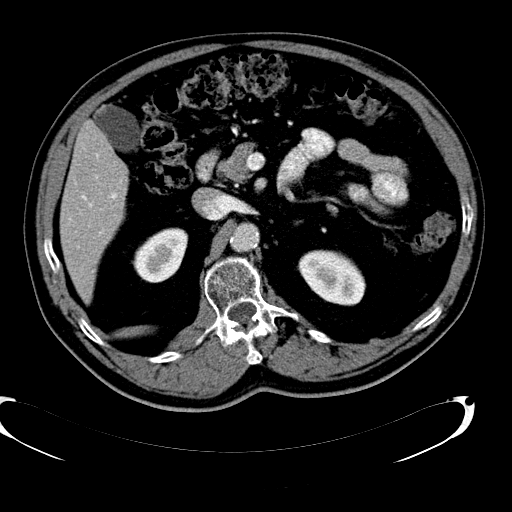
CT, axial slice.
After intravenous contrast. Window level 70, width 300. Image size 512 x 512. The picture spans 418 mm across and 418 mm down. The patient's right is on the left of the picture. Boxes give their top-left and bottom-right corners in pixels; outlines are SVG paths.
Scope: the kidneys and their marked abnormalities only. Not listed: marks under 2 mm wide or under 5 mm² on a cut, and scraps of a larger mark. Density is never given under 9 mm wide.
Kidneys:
Right kidney tissue: outline M168 229H180L183 230L187 235V245L183 261L181 262L179 268L176 270L173 276L161 280L157 283L148 282L147 280L143 279L137 272L135 266L137 251L152 236Z, at the level of its upper pole. Left kidney tissue: outline M314 251H328L342 255L348 258L358 268L365 283L363 298L358 304L341 305L331 303L321 298L311 289L303 275L301 274L299 262L301 257L308 254L309 252Z, at the level of its upper pole.
No focal abnormality is marked in either kidney on this image.